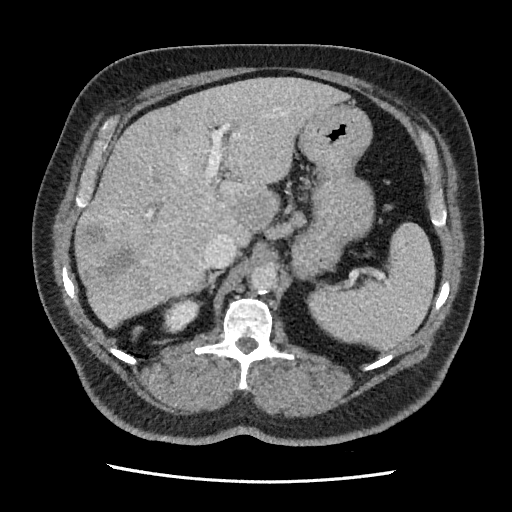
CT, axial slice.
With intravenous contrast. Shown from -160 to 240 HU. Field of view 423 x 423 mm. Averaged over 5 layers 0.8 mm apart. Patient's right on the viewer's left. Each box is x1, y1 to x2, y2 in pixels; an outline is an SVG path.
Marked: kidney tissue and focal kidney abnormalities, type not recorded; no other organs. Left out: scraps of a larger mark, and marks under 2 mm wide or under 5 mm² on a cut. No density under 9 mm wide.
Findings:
Right kidney tissue: outline M185 301H193L198 304V310L196 316L184 329L175 332L170 331L165 326L167 311L171 307Z; the slice crosses its upper third. This cut lies at the very end of the left kidney.
The right kidney shows no marked focal abnormality here.